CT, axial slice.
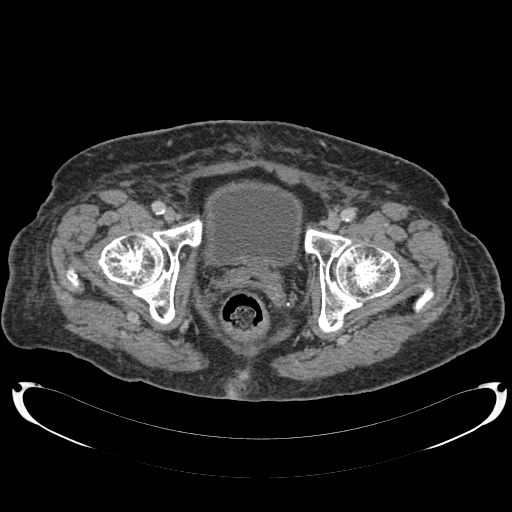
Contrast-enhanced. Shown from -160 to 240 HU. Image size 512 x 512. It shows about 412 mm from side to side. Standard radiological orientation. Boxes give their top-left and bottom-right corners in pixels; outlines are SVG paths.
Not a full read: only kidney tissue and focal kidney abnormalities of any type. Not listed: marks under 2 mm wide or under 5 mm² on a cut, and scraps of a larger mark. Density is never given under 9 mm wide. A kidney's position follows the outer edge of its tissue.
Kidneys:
This slice is about 16 cm below the level of the kidneys and shows no kidney.